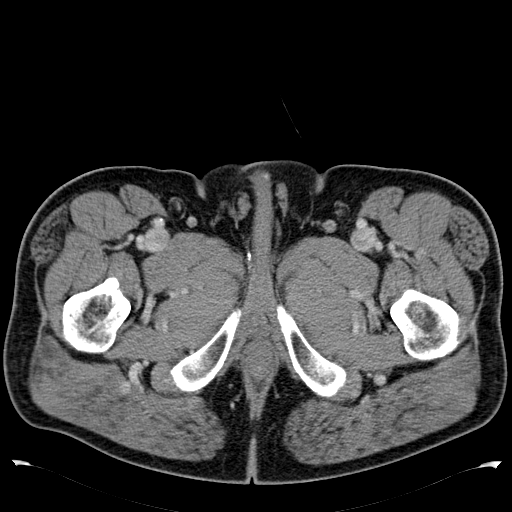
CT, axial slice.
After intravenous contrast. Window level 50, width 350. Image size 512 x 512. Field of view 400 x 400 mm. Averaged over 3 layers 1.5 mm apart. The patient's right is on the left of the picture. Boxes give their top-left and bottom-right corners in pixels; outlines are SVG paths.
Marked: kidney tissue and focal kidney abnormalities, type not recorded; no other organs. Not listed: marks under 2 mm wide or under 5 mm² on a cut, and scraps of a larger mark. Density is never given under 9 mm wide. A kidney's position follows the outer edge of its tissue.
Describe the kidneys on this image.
No kidney is on this slice, which lies about 23 cm below the level of the kidneys.